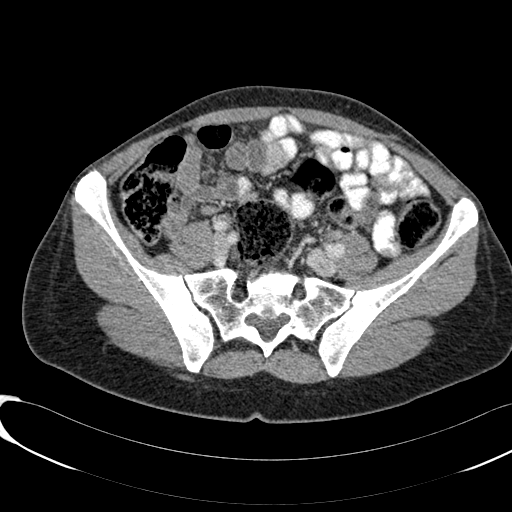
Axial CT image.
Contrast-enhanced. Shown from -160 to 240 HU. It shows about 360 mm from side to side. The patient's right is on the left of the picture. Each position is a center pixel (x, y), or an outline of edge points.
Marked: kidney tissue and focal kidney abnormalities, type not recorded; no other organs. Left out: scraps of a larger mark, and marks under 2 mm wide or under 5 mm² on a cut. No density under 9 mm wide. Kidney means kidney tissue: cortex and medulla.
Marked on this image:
No kidney is on this slice, which lies about 6 cm below the level of the kidneys.